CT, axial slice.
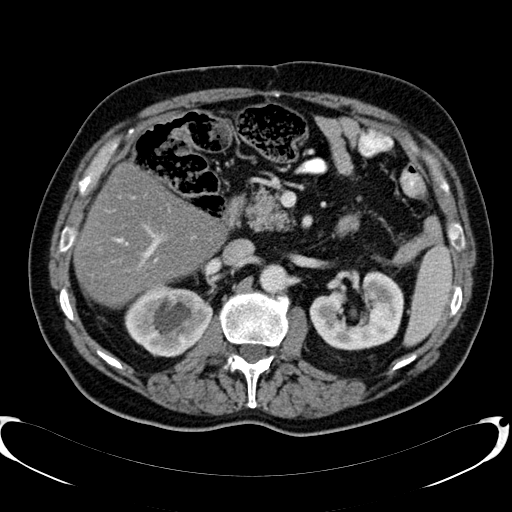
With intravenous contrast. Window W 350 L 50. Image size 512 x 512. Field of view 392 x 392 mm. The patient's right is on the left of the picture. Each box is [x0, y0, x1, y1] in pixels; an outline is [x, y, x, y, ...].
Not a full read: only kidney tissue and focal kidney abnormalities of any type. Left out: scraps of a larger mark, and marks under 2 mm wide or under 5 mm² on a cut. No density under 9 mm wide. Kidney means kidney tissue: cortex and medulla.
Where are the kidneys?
Right kidney [123, 283, 215, 359]; the slice crosses its upper third. Left kidney [308, 270, 406, 352].
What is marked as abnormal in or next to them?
No abnormality is recorded in either kidney on this cut.